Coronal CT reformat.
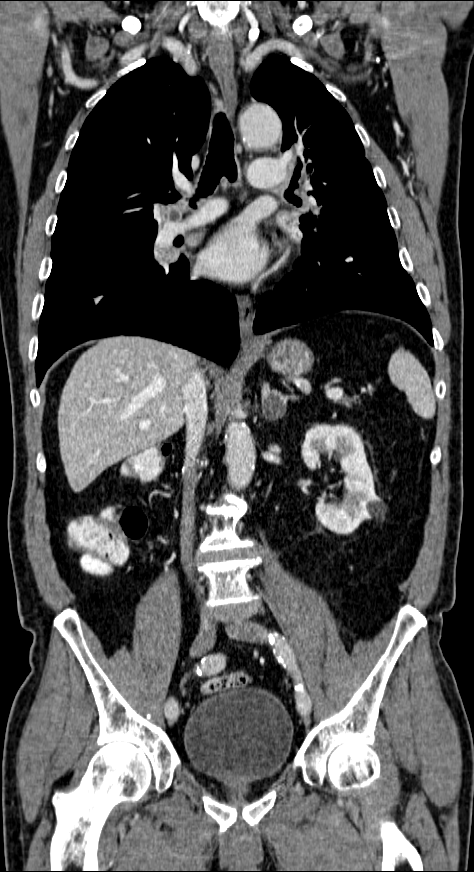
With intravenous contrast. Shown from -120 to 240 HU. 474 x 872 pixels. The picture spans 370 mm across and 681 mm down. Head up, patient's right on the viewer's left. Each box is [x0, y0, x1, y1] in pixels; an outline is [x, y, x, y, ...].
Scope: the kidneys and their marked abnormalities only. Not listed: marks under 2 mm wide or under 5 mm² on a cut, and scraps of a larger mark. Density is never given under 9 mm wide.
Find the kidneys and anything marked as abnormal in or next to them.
The right renal fossa holds no kidney. Left kidney tissue: outline [317, 424, 329, 424, 331, 426, 333, 426, 335, 424, 347, 424, 355, 432, 357, 432, 362, 440, 366, 458, 374, 478, 375, 492, 378, 498, 375, 501, 369, 501, 366, 505, 371, 518, 369, 520, 365, 520, 356, 530, 347, 536, 343, 536, 336, 532, 332, 532, 328, 528, 324, 528, 317, 520, 316, 507, 321, 497, 324, 497, 326, 501, 341, 503, 347, 492, 344, 479, 346, 476, 340, 464, 340, 457, 335, 451, 333, 451, 329, 454, 326, 453, 323, 455, 320, 460, 320, 465, 315, 468, 308, 467, 305, 463, 305, 460, 302, 455, 302, 445, 308, 430, 313, 428].
The left kidney has a focal abnormality of 1.9 x 1.6 cm, lateral part, at [364, 497, 388, 521]; attenuation near 0 HU, darker than the nearby kidney tissue (about 145 HU).